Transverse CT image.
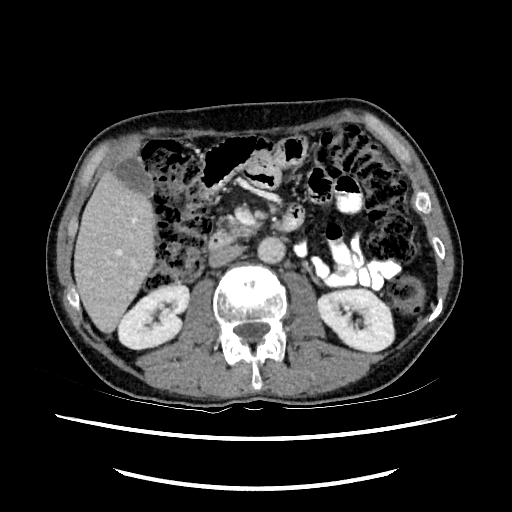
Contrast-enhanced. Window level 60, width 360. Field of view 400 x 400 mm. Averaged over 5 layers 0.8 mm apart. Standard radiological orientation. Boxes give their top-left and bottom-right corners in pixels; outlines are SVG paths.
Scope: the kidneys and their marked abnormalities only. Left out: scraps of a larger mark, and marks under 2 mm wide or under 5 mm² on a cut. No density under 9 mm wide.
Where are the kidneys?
Right kidney tissue: x1=117 y1=284 x2=190 y2=350. Left kidney tissue: x1=316 y1=286 x2=396 y2=354; the slice crosses its lower third.
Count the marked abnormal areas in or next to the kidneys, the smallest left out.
None.
No focal abnormality is marked in either kidney on this image.